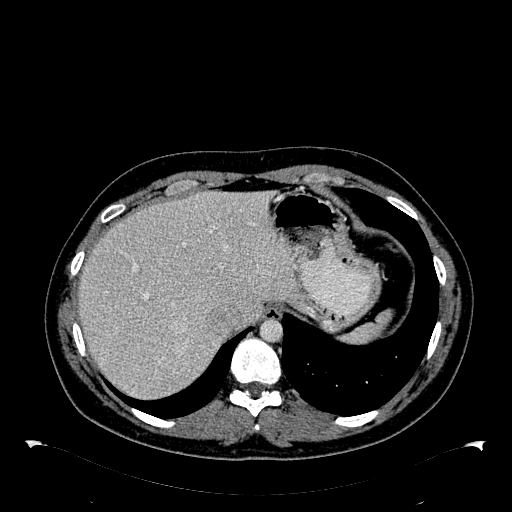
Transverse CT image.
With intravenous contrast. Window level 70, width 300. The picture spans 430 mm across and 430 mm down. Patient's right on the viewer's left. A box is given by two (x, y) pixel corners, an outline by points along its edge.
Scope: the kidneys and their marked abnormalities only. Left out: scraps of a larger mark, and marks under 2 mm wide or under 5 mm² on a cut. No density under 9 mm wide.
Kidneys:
The slice lies above the level of the kidneys, by roughly 4 cm; no kidney tissue is cut.